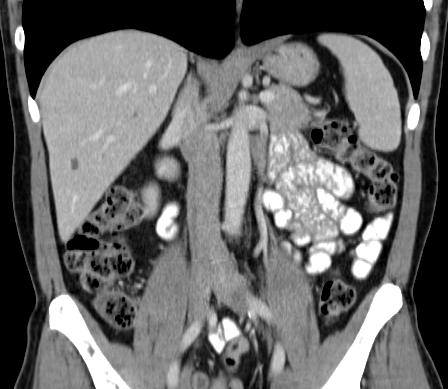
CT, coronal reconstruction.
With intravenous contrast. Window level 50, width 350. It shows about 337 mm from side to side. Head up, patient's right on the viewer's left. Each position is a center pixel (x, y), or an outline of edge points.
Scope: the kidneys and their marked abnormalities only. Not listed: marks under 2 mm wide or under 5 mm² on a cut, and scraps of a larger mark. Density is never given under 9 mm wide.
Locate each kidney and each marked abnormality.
Right kidney tissue: outline (150, 185) (156, 185) (159, 188) (159, 205) (155, 215) (153, 216) (150, 216) (148, 214) (147, 209) (144, 204) (144, 190) (146, 187). The left kidney is not seen on this cut.
The right kidney shows no marked abnormality here.